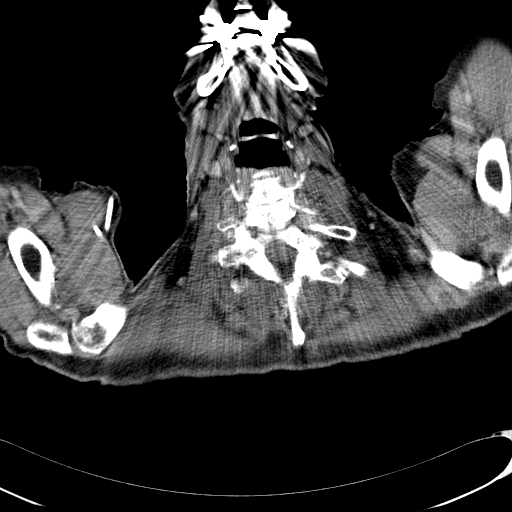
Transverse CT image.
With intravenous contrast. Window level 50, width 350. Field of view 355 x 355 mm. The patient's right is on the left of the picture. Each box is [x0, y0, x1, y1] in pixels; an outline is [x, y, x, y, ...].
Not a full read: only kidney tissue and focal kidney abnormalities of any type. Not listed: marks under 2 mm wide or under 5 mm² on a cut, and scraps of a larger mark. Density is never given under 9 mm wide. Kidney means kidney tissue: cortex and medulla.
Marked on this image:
This slice is roughly 27 cm above the level of the kidneys and shows no kidney.